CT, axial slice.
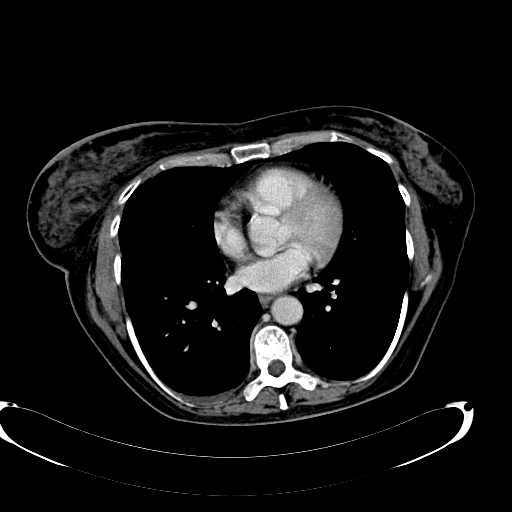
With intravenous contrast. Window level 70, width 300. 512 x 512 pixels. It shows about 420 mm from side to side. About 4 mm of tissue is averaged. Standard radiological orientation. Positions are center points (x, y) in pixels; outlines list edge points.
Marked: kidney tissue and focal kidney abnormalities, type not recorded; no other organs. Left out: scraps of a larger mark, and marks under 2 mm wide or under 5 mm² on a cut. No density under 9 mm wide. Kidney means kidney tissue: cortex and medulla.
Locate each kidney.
No kidney is on this slice, which lies about 10 cm above the level of the kidneys.
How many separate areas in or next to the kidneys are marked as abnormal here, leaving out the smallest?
None.